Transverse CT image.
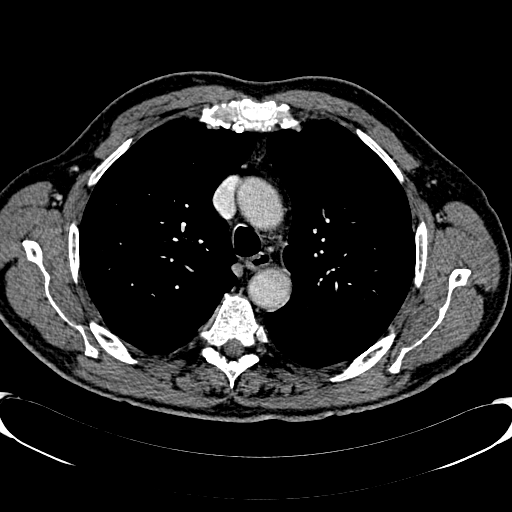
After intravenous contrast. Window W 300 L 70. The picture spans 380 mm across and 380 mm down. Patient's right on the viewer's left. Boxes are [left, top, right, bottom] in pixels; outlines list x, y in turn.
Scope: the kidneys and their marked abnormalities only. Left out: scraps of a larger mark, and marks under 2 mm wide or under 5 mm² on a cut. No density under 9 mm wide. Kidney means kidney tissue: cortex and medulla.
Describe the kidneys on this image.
This slice is roughly 20 cm above the level of the kidneys and shows no kidney.